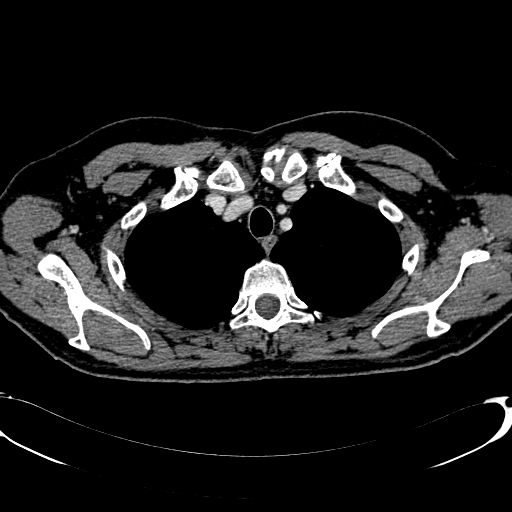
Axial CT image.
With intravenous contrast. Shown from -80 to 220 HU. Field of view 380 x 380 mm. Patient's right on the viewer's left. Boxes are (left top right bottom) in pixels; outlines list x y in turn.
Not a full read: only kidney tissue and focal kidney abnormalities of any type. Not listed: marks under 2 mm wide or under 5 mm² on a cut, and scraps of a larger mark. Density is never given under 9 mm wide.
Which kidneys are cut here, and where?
This slice is roughly 21 cm above the level of the kidneys and shows no kidney.
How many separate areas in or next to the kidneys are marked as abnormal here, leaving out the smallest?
None.